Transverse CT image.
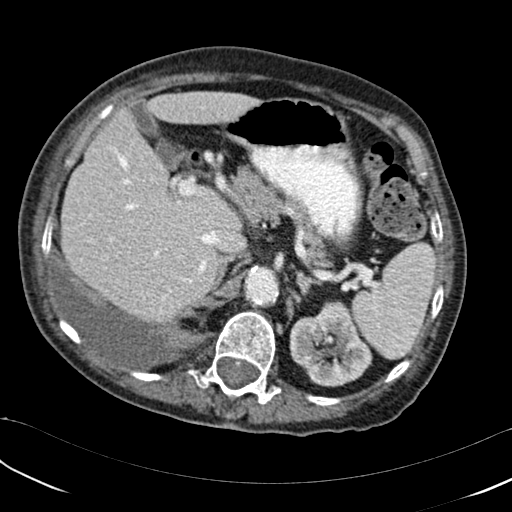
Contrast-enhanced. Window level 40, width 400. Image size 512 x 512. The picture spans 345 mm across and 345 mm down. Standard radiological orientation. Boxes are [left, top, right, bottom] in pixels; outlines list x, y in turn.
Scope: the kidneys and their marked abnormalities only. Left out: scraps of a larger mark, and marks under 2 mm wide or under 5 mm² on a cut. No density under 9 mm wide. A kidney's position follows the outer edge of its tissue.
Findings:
There is no right kidney. Left kidney tissue: [287, 301, 373, 388], cut through its upper pole.